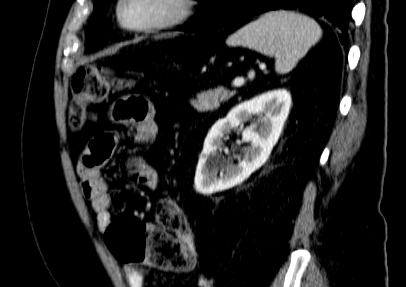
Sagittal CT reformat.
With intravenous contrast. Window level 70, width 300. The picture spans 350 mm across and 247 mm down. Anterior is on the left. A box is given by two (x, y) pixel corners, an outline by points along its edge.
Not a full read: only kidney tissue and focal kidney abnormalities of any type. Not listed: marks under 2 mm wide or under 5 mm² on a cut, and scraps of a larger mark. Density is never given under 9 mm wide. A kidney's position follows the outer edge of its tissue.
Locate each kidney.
Left kidney tissue: outline (275, 89) (284, 89) (289, 92) (291, 98) (291, 106) (280, 138) (273, 148) (266, 163) (256, 171) (254, 171) (241, 185) (230, 188) (223, 192) (217, 192) (213, 195) (202, 195) (197, 192) (194, 186) (196, 167) (199, 159) (205, 155) (202, 153) (203, 144) (211, 127) (218, 119) (223, 118) (227, 115) (236, 105) (243, 101) (247, 101) (266, 91).
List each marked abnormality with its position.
Focal lesion of the left kidney, anterior lower third, 19 mm, at (203, 152)-(226, 170); mean about 10 HU, near water density.